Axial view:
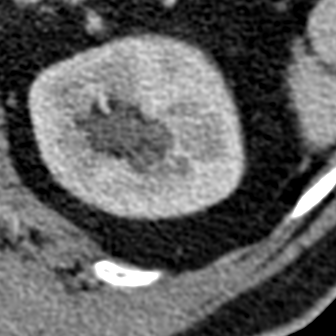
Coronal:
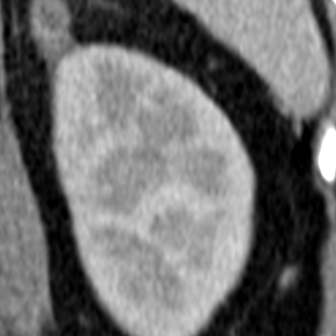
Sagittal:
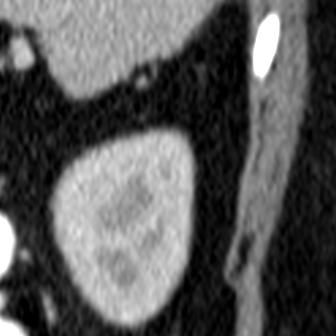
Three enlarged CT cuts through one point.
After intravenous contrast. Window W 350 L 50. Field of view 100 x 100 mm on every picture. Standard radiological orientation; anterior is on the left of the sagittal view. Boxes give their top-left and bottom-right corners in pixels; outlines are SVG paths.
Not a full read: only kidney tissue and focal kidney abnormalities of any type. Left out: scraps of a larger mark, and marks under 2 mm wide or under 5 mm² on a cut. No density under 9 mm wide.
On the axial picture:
Left kidney tissue: x1=24 y1=33 x2=247 y2=224.
No focal abnormality is recorded in the left kidney on this cut.
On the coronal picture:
Left kidney x1=50 y1=40 x2=260 y2=335.
No focal abnormality is recorded in the left kidney on this cut.
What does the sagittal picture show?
The left renal parenchyma is at x1=49 y1=129 x2=199 y2=331.
The left kidney shows no marked focal abnormality here.